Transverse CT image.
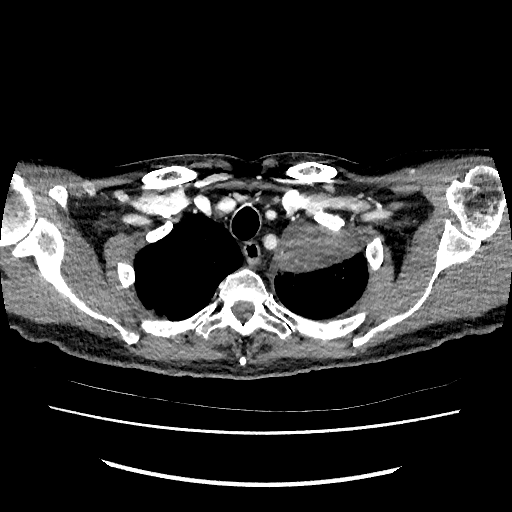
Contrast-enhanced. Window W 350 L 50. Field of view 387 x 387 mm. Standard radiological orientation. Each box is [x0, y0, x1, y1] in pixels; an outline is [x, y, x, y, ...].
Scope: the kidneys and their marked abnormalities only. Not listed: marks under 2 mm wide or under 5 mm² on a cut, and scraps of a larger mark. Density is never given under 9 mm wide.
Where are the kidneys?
The slice lies above the level of the kidney, by about 25 cm; no kidney tissue is cut.
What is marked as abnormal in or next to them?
None.